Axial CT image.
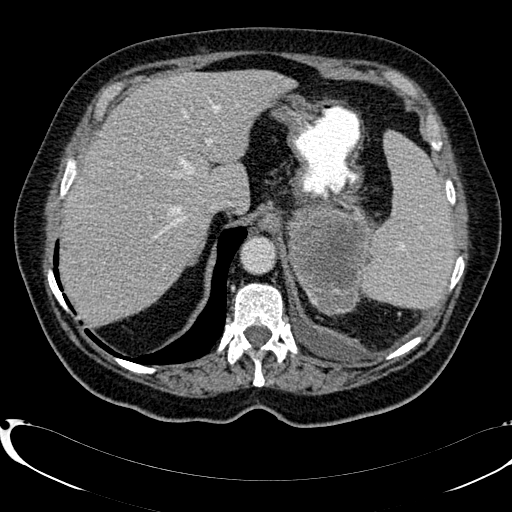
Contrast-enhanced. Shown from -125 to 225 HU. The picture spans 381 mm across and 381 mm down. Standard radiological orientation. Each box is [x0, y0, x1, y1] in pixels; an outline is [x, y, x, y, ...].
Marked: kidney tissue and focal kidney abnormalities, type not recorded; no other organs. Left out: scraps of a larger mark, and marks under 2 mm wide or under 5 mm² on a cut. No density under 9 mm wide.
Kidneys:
No right kidney on this image. No left kidney tissue is outlined on this cut, only the mass.
82 x 64 mm mass next to the left kidney, outline [316, 208, 332, 208, 356, 214, 365, 219, 368, 222, 371, 229, 369, 248, 359, 276, 359, 290, 357, 302, 350, 310, 344, 313, 331, 314, 322, 311, 309, 297, 291, 263, 291, 222, 294, 216, 298, 213]; more likely arising from the adrenal gland than from the kidney; mean about 45 HU.